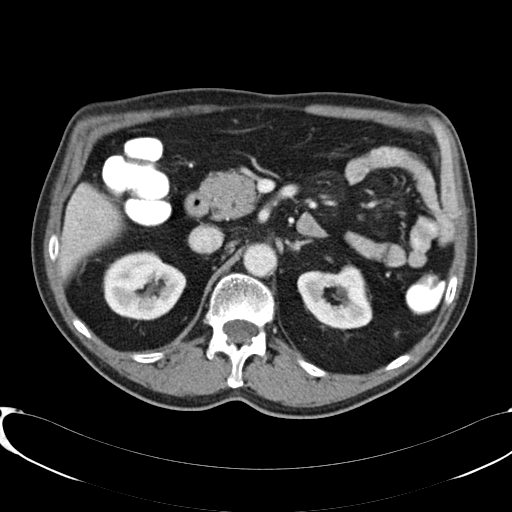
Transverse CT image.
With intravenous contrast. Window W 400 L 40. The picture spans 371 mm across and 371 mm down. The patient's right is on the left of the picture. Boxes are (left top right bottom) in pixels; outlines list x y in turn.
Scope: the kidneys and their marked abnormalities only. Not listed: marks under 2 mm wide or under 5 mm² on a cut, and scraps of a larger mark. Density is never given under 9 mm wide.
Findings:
Right kidney tissue: outline (145 253 156 255 160 259 162 264 171 266 172 268 177 269 179 272 181 272 185 276 186 280 184 291 179 296 178 301 175 303 173 308 161 316 154 317 153 319 149 320 137 319 136 317 121 316 119 313 113 311 110 308 108 302 106 301 106 275 108 274 108 270 121 258 127 257 128 255). Left kidney tissue: outline (348 266 359 270 360 274 363 277 364 289 366 290 368 304 370 305 371 309 371 320 366 326 356 328 337 328 327 326 326 324 320 322 306 308 304 300 302 299 302 296 297 288 297 281 299 276 303 275 306 272 334 273 335 275 337 275).
No lesion is recorded in either kidney on this cut.